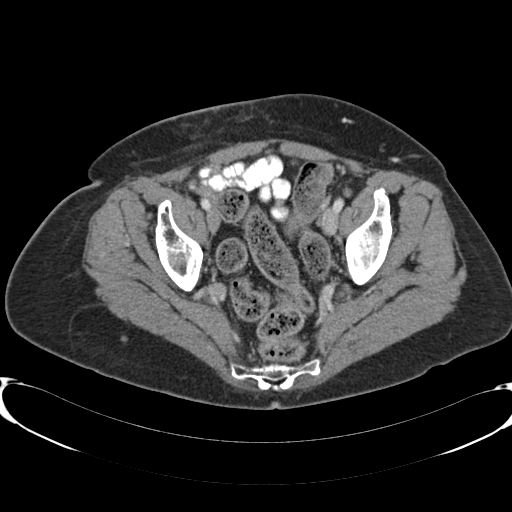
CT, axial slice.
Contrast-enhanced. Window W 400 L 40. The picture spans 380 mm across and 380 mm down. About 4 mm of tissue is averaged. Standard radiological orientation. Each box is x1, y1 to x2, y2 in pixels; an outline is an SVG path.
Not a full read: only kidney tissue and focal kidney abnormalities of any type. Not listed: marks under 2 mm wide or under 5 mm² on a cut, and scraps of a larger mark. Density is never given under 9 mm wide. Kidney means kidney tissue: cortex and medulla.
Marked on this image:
This slice is about 12 cm below the level of the kidneys and shows no kidney.